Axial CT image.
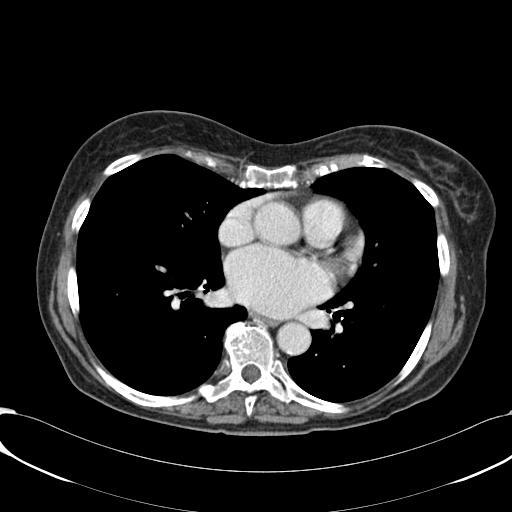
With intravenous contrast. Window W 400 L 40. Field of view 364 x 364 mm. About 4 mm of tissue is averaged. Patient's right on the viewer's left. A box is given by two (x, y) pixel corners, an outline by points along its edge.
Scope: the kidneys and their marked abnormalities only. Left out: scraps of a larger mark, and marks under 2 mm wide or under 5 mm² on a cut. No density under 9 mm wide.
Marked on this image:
The slice lies above the level of the kidneys, by roughly 14 cm; no kidney tissue is cut.